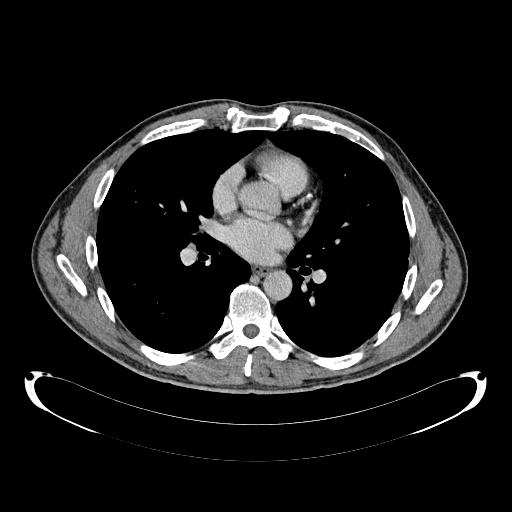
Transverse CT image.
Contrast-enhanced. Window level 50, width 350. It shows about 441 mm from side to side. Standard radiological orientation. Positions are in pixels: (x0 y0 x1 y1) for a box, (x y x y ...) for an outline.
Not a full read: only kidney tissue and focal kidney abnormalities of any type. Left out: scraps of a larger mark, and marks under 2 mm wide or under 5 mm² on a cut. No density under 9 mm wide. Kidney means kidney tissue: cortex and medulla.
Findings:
The slice lies above the level of the kidneys, by roughly 14 cm; no kidney tissue is cut.